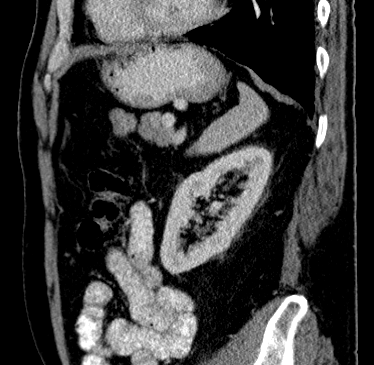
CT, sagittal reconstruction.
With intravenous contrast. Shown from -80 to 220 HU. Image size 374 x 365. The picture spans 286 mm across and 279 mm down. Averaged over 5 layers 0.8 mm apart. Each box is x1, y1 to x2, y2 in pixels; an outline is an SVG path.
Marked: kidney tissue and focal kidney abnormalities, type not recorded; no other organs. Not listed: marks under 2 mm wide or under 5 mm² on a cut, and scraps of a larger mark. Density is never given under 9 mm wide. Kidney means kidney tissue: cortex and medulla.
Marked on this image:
Left kidney tissue: outline M251 145L262 146L271 152L272 171L267 185L264 188L259 200L256 203L251 214L242 225V233L240 237L227 244V239L232 235L230 233L217 235L214 239V248L216 250H221L218 255L212 257L205 263L201 264L194 269L179 275H172L163 266L160 257V250L163 235L165 232L167 216L179 186L183 180L189 175L194 172L202 170L214 160L235 150Z.
- Left renal focal abnormality, at x1=213 y1=232 x2=233 y2=251; seen only at its margin on this cut.